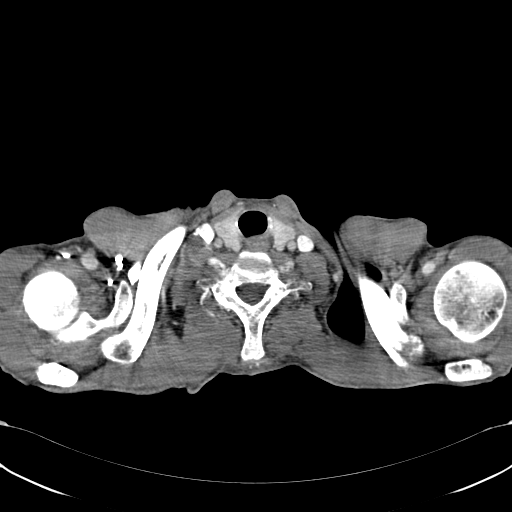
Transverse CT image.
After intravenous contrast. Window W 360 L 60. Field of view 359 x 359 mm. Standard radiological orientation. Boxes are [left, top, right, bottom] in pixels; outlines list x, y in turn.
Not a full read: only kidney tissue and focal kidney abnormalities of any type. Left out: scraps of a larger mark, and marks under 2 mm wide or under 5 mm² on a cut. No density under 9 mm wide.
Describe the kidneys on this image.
This slice is roughly 32 cm above the level of the kidney and shows no kidney.